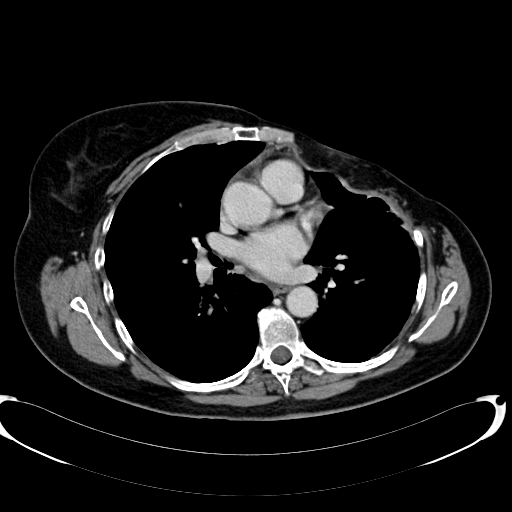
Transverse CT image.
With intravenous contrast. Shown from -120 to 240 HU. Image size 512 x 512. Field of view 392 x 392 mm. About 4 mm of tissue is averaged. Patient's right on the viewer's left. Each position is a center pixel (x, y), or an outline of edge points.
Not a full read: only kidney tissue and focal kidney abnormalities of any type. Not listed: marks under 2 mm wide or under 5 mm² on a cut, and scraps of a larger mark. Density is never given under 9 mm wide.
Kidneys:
No kidney is on this slice, which lies roughly 13 cm above the level of the kidneys.